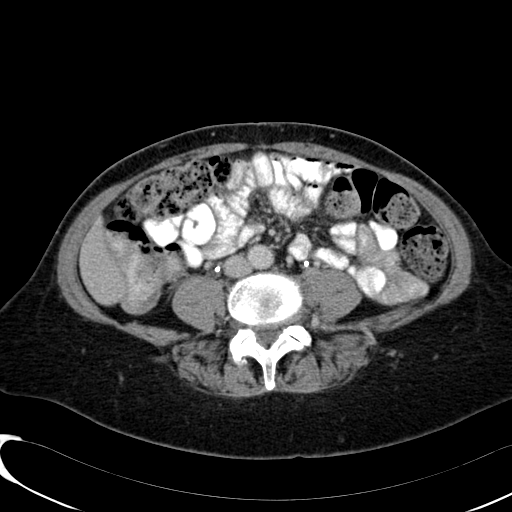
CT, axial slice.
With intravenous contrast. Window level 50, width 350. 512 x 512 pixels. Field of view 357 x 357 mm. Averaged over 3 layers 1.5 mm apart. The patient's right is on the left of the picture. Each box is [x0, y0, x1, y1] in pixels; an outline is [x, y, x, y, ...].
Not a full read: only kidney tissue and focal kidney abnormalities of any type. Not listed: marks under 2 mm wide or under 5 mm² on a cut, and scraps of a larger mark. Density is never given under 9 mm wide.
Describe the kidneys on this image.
This slice is less than 3 cm below the level of the kidneys and shows no kidney.